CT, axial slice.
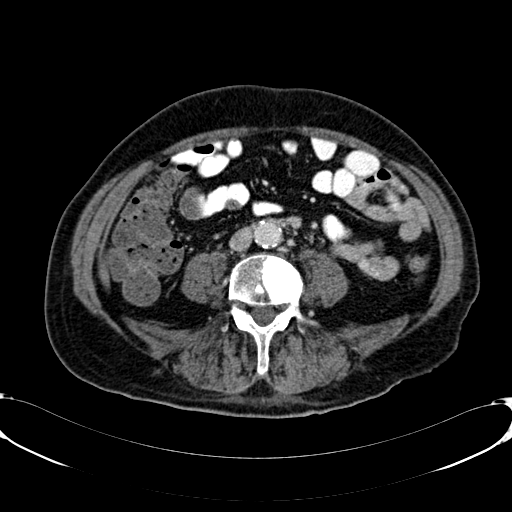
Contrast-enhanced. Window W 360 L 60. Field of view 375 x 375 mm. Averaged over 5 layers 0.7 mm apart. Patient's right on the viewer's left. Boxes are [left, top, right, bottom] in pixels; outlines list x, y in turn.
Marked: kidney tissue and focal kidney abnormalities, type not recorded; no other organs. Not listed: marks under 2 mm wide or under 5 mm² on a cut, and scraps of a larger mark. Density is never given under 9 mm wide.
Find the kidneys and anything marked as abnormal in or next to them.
The slice lies below the level of the kidneys, by less than 3 cm; no kidney tissue is cut.